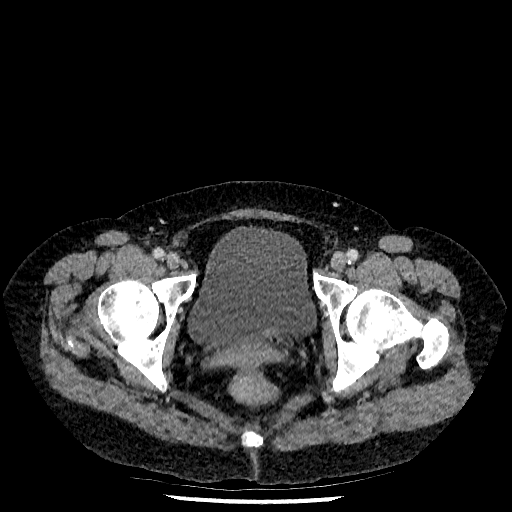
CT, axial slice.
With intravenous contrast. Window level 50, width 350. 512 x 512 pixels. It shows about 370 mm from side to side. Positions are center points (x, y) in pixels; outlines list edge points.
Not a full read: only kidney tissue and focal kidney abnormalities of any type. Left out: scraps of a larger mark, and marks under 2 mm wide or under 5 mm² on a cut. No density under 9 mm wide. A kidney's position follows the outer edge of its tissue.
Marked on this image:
No kidney is on this slice, which lies about 15 cm below the level of the kidneys.